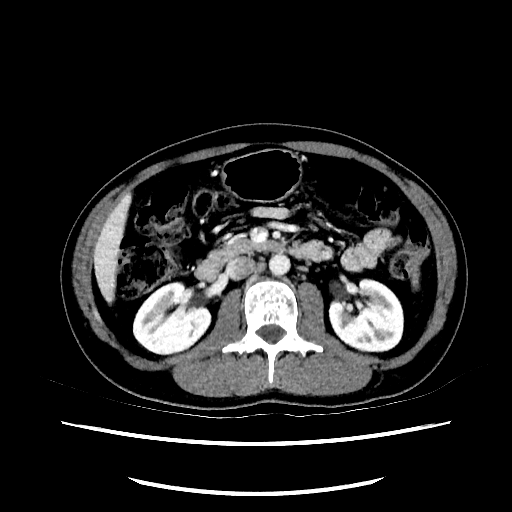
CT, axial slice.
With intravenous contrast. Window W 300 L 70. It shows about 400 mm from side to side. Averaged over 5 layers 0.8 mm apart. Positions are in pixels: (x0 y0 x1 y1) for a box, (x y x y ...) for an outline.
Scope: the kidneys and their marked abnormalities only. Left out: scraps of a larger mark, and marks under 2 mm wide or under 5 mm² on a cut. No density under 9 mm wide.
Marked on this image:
Right kidney tissue: outline (174 282 181 283 184 286 184 291 180 299 169 309 168 311 172 315 179 315 190 313 199 307 204 307 210 312 211 322 204 334 189 347 171 354 158 354 146 348 137 340 133 333 134 319 136 319 136 315 145 301 150 296 168 284), cut through its interpolar region. Left kidney tissue: outline (363 279 376 280 388 287 396 295 400 302 404 316 403 335 394 347 380 351 364 351 356 349 345 342 336 333 331 325 329 319 329 309 333 301 335 300 342 301 349 310 349 312 357 318 359 316 359 313 366 307 369 301 368 299 370 299 367 298 369 296 368 296 362 296 361 280), at the level of its interpolar region.
No focal lesion is recorded in either kidney on this cut.